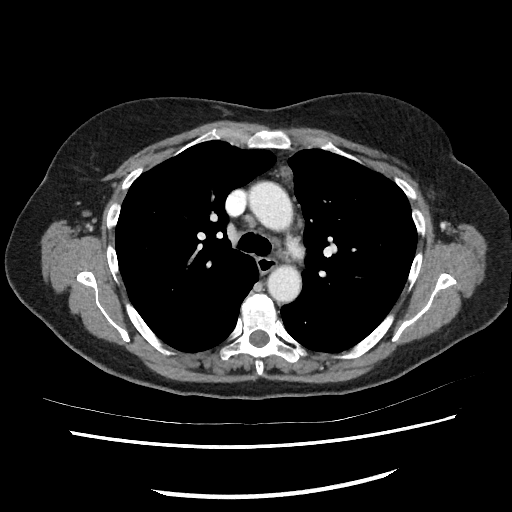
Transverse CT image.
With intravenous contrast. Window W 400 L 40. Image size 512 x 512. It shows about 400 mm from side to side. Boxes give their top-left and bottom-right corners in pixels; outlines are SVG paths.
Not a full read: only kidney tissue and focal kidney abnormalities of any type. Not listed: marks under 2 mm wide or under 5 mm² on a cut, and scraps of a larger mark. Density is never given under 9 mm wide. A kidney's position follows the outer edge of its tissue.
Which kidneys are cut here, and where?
No kidney is on this slice, which lies about 15 cm above the level of the kidneys.
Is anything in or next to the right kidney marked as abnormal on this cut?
No.
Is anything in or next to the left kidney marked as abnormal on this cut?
No.